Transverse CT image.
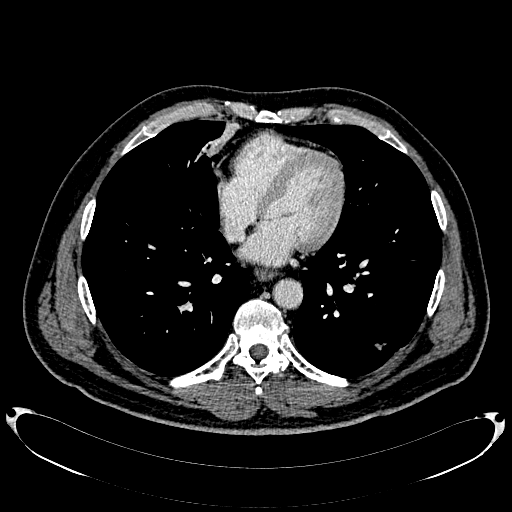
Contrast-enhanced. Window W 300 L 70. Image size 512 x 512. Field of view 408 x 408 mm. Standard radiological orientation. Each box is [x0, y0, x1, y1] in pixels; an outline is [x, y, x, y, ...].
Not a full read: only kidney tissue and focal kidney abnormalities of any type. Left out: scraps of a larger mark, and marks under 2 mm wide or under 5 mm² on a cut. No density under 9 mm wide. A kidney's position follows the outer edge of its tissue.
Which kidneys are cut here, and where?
This slice is roughly 13 cm above the level of the kidneys and shows no kidney.
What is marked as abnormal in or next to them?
None.